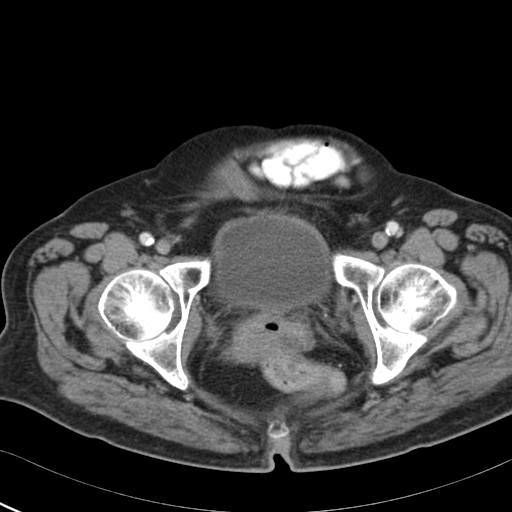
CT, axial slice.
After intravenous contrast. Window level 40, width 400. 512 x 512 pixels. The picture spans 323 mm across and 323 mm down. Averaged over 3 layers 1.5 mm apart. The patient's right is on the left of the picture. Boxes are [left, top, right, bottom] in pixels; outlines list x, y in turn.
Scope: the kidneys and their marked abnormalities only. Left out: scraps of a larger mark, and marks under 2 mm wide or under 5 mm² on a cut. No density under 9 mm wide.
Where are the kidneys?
The slice lies below the level of the kidneys, by about 16 cm; no kidney tissue is cut.
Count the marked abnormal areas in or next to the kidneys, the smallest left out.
None.